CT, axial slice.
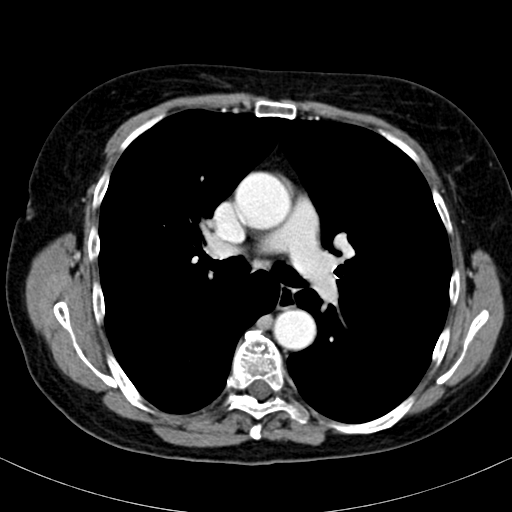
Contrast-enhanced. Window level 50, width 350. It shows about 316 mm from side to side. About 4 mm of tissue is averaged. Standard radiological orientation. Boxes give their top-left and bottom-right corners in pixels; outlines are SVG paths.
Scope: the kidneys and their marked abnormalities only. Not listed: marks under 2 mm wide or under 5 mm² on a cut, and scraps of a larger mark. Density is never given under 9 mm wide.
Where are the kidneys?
This slice is about 9 cm above the level of the kidneys and shows no kidney.
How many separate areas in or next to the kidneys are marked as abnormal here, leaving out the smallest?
None.